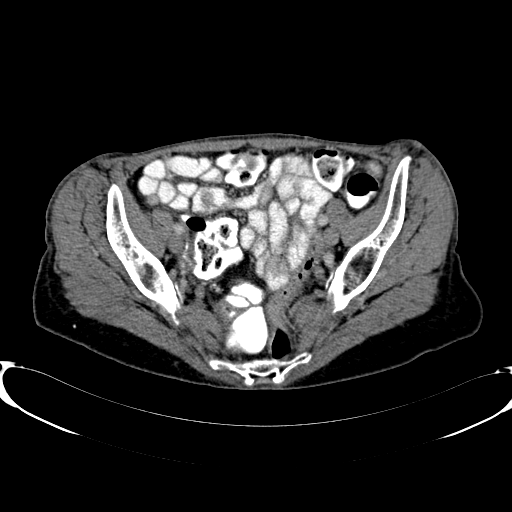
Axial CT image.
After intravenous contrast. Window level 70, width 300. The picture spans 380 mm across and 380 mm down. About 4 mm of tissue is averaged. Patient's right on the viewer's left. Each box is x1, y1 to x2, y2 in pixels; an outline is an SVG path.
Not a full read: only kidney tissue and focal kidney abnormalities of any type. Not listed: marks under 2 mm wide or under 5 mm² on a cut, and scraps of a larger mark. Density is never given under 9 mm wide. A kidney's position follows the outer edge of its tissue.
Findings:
The slice lies below the level of the kidneys, by about 9 cm; no kidney tissue is cut.